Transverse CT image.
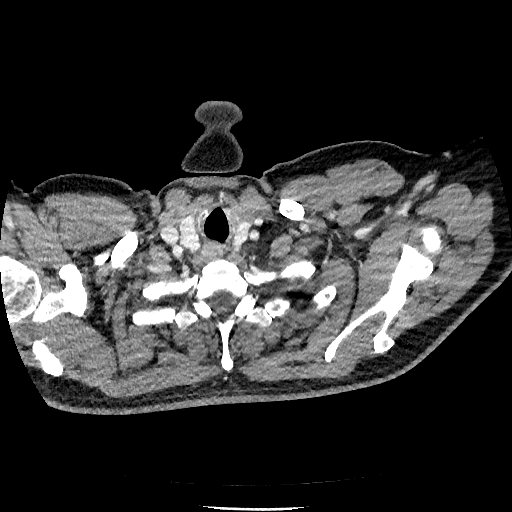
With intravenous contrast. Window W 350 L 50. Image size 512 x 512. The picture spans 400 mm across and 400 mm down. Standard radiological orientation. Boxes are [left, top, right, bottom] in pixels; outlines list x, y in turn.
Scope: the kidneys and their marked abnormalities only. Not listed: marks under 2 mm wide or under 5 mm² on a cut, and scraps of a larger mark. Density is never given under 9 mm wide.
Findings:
This slice is roughly 24 cm above the level of the kidney and shows no kidney.